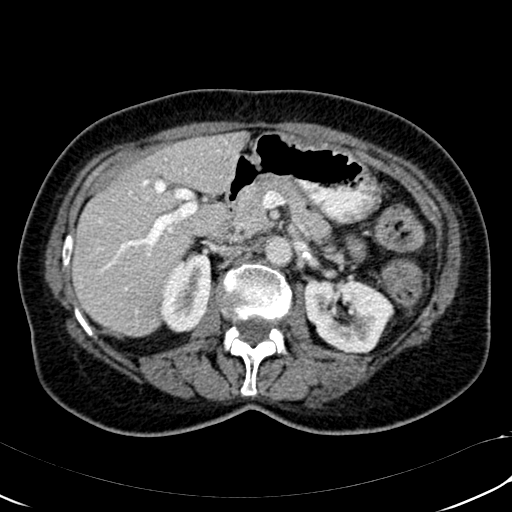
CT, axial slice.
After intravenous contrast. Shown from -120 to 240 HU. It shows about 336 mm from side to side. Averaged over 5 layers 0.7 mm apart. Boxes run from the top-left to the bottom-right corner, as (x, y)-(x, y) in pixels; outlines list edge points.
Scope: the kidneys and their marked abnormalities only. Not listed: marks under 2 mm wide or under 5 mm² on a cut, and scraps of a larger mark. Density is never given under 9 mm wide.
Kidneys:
Right kidney tissue: outline (194, 255) (202, 255) (206, 257) (211, 265) (211, 287) (209, 302) (204, 316) (199, 324) (193, 330) (175, 332) (164, 322) (161, 315) (160, 299) (162, 289) (176, 265) (180, 262) (186, 262), at the level of its upper pole. Left kidney tissue: outline (311, 281) (316, 281) (321, 284) (323, 282) (328, 282) (338, 286) (339, 300) (330, 303) (326, 308) (332, 311) (333, 319) (343, 326) (349, 326) (357, 320) (351, 316) (348, 306) (342, 303) (342, 289) (346, 282) (362, 283) (363, 285) (369, 286) (379, 291) (391, 303) (394, 307) (394, 311) (386, 324) (374, 349) (367, 353) (355, 353) (336, 348) (322, 339) (322, 337) (319, 335) (317, 331) (316, 325) (309, 319) (306, 312) (305, 290).
No focal abnormality is recorded in either kidney on this cut.